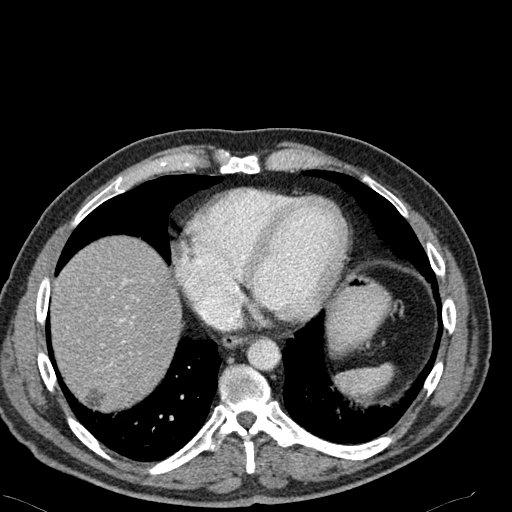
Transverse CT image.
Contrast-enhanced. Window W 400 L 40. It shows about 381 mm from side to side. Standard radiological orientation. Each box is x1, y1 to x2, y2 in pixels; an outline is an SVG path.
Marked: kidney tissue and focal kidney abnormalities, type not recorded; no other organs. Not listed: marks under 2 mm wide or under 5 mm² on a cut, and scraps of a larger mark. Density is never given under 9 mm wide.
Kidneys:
The slice lies above the level of the kidneys, by roughly 8 cm; no kidney tissue is cut.